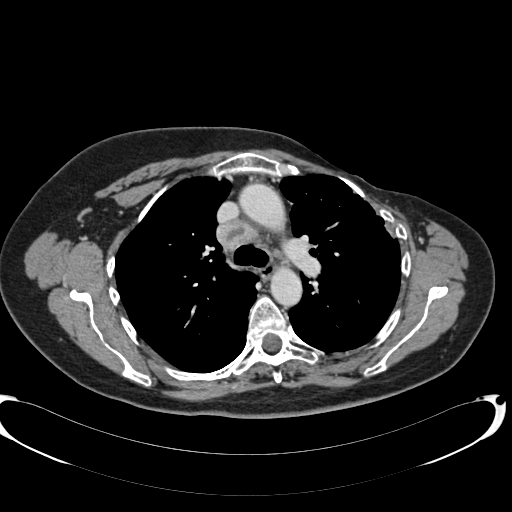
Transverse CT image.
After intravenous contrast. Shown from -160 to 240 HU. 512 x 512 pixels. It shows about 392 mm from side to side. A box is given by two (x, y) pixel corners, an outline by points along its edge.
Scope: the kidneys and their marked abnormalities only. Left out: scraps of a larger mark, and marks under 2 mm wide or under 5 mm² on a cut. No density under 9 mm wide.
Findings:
No kidney is on this slice, which lies roughly 18 cm above the level of the kidneys.